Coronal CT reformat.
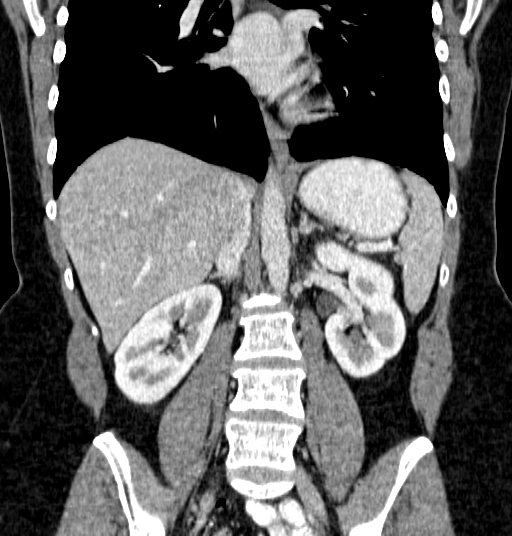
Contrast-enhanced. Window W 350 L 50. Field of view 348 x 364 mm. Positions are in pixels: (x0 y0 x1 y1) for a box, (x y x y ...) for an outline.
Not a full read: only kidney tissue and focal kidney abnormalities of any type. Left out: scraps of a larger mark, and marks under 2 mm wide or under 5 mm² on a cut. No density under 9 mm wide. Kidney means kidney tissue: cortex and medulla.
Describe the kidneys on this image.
Right kidney tissue: outline (197 285 215 285 222 296 221 311 205 348 181 382 162 399 152 404 141 404 139 402 136 402 121 391 115 380 114 358 119 345 140 318 159 302 167 300 179 291 190 289 191 287 195 287). Left kidney tissue: outline (325 241 333 241 349 252 352 252 354 254 360 254 364 256 367 260 371 260 379 265 382 265 393 276 394 291 392 297 403 313 403 319 407 332 405 335 404 344 399 353 392 358 387 358 381 369 367 377 354 377 350 375 335 358 328 344 327 335 325 333 325 324 330 316 345 316 345 335 349 335 353 331 356 333 360 333 363 337 365 337 365 329 368 325 367 316 369 312 364 307 361 306 361 302 358 299 359 297 350 289 348 273 345 271 335 271 333 269 329 269 319 262 317 256 318 250 321 246 321 243).
No abnormality is recorded in either kidney on this cut.